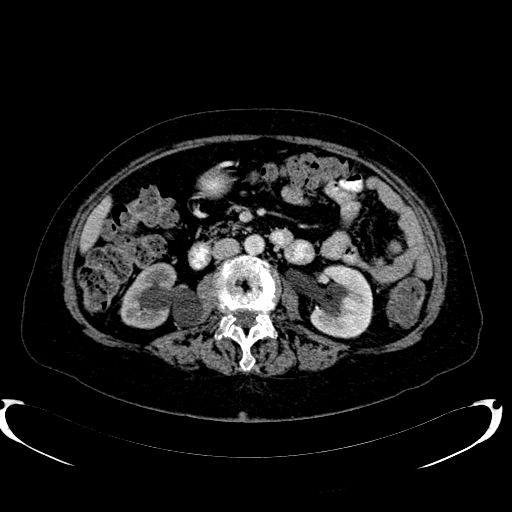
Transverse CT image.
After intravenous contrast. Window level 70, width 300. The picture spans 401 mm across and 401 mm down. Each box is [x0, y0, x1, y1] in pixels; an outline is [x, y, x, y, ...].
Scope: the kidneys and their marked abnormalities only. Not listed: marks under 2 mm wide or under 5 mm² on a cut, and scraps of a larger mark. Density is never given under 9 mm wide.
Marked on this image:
Right kidney tissue: outline [158, 263, 170, 264, 174, 268, 176, 273, 174, 286, 172, 287, 172, 290, 169, 292, 162, 289, 158, 289, 156, 286, 152, 287, 142, 296, 140, 305, 143, 308, 159, 308, 160, 306, 165, 306, 166, 308, 169, 308, 169, 313, 167, 314, 166, 319, 156, 327, 139, 328, 130, 326, 129, 324, 126, 324, 124, 322, 120, 313, 126, 291, 130, 288, 130, 286, 133, 284, 144, 269, 152, 266, 153, 264], at the level of its lower pole. Left kidney tissue: outline [331, 266, 346, 266, 356, 269, 368, 281, 370, 289, 372, 290, 372, 320, 370, 321, 369, 327, 359, 336, 343, 338, 327, 335, 326, 333, 319, 331, 317, 328, 315, 328, 312, 323, 312, 313, 315, 308, 321, 308, 326, 310, 327, 312, 332, 313, 337, 312, 340, 309, 340, 304, 342, 302, 343, 297, 345, 296, 345, 290, 333, 281, 330, 277, 328, 277, 325, 273, 323, 273, 324, 269], at the level of its mid portion.
No focal abnormality is recorded in either kidney on this cut.